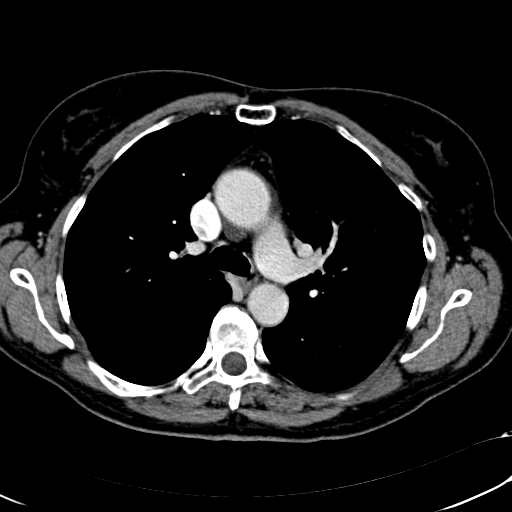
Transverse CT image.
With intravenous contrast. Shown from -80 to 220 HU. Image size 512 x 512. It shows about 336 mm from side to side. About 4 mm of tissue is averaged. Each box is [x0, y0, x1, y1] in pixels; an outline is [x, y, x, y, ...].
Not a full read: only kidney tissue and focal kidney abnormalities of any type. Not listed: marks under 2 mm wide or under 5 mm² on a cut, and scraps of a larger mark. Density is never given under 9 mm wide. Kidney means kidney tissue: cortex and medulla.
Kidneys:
No kidney is on this slice, which lies about 17 cm above the level of the kidneys.